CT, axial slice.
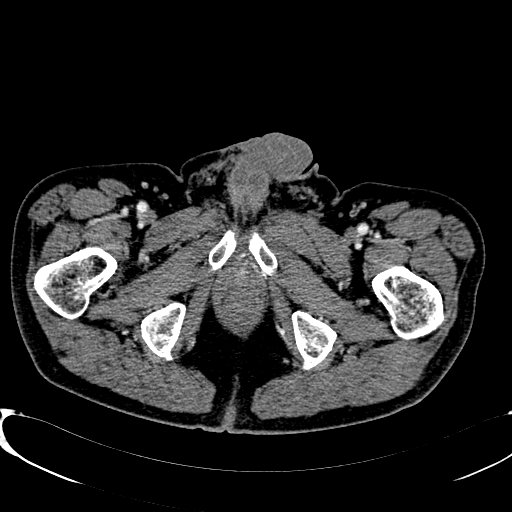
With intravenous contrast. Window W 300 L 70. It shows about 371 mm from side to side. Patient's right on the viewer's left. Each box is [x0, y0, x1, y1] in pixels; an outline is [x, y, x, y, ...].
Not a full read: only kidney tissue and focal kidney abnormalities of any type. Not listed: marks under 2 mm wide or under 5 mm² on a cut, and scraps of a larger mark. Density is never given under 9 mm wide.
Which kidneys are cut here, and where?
No kidney is on this slice, which lies about 22 cm below the level of the kidneys.
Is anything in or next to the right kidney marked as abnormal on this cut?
No.
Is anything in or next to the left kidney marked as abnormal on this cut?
No.